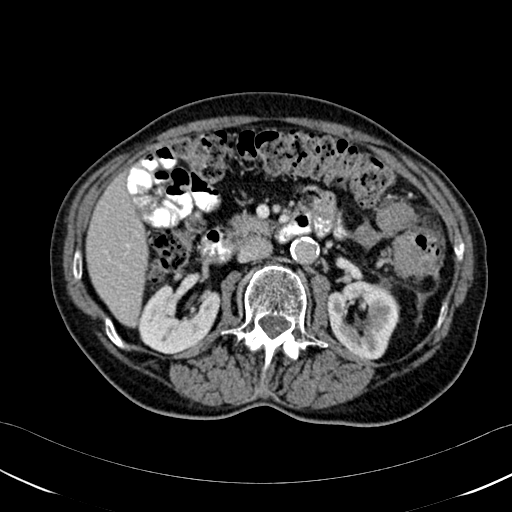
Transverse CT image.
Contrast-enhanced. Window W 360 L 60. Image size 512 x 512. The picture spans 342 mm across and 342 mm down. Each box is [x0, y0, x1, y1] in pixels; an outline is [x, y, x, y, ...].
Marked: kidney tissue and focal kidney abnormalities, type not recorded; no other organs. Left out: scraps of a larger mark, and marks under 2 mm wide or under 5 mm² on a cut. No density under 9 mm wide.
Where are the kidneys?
Right kidney tissue: outline [165, 286, 169, 286, 172, 289, 172, 298, 168, 305, 166, 315, 169, 317, 174, 317, 175, 319, 180, 320, 181, 322, 186, 319, 191, 319, 199, 312, 199, 308, 201, 307, 202, 303, 202, 298, 208, 292, 216, 292, 220, 298, 219, 311, 217, 312, 216, 319, 214, 320, 213, 325, 211, 326, 211, 329, 208, 332, 208, 334, 196, 346, 184, 350, 183, 352, 178, 353, 177, 355, 165, 355, 164, 353, 159, 352, 155, 349, 151, 349, 142, 341, 141, 332, 139, 331, 139, 322, 141, 321, 141, 316, 144, 312, 145, 305, 162, 287]; the slice crosses its interpolar region. Left kidney tissue: outline [358, 282, 374, 285, 385, 290, 391, 295, 397, 304, 397, 319, 392, 328, 388, 343, 381, 352, 383, 355, 377, 360, 368, 360, 364, 356, 356, 355, 355, 353, 349, 350, 338, 340, 330, 324, 328, 309, 328, 300, 330, 296, 335, 293, 341, 294, 347, 286].
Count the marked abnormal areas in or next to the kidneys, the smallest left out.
None to list on this cut.
The right kidney shows no marked lesion here.